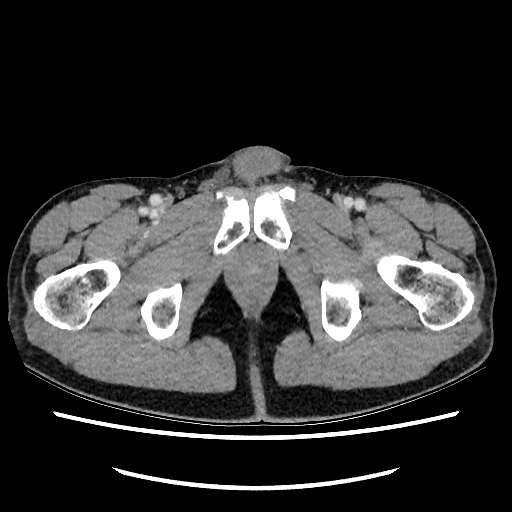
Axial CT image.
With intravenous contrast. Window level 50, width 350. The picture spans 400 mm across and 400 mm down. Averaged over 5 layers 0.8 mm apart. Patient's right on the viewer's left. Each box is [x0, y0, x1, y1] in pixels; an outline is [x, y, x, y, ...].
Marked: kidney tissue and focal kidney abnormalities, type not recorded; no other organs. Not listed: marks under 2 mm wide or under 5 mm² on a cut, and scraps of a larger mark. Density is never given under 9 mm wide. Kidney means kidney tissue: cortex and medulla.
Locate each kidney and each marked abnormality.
This slice is about 23 cm below the level of the kidneys and shows no kidney.